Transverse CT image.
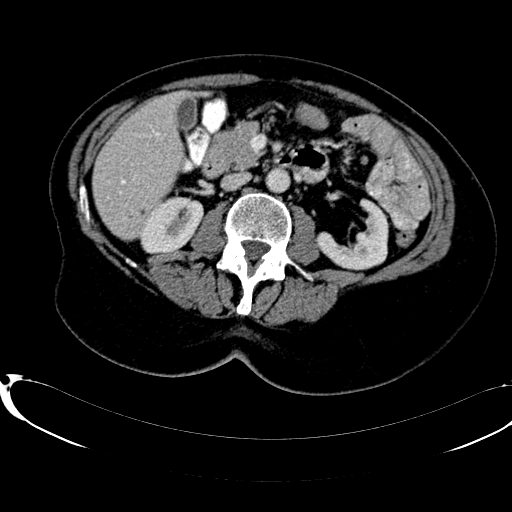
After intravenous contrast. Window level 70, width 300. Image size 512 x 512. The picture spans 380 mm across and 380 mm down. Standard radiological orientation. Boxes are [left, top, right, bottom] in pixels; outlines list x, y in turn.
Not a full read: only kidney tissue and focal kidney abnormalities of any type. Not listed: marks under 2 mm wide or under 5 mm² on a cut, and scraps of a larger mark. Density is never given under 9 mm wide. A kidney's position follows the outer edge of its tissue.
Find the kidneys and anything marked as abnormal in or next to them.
The right renal parenchyma is at [139, 196, 205, 254]; the slice crosses its upper pole. Left kidney [315, 197, 390, 273]; the slice crosses its interpolar region.
No focal abnormality is marked in either kidney on this image.